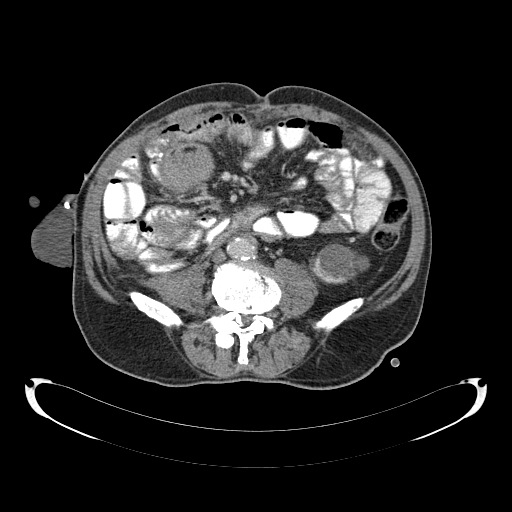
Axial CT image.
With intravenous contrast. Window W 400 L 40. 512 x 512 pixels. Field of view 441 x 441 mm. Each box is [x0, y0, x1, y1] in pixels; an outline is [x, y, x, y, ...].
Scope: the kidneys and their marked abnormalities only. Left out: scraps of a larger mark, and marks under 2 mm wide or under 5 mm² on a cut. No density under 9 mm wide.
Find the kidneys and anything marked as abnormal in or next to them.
The right kidney is not seen on this cut. Left kidney tissue: outline [317, 255, 319, 255, 319, 265, 325, 276, 334, 278, 341, 278, 342, 279, 346, 278, 350, 279, 350, 281, 342, 285, 330, 285, 321, 282, 318, 279, 315, 271, 310, 269, 311, 260, 313, 258, 315, 258], at the level of its lower pole.
46 x 30 mm lesion of the left kidney, anterolateral part, outline [328, 244, 340, 244, 350, 249, 353, 254, 354, 260, 354, 257, 357, 255, 366, 255, 369, 258, 370, 268, 367, 271, 356, 272, 354, 268, 352, 267, 350, 279, 324, 276, 319, 266, 319, 251]; attenuation near 20 HU, hypodense to the adjacent parenchyma (50 HU).